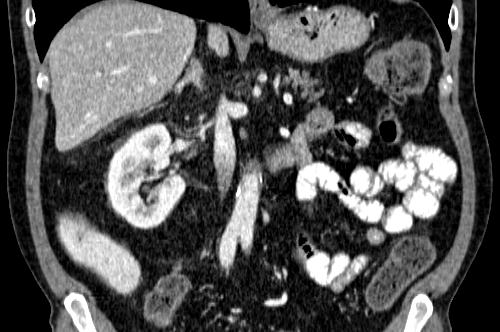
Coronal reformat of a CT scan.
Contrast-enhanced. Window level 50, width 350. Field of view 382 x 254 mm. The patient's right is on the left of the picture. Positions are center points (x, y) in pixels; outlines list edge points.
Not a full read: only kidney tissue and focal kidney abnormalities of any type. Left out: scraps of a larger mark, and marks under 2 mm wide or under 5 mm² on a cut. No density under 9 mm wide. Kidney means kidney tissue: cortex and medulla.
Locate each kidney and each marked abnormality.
Right kidney tissue: outline (149, 126) (165, 126) (170, 134) (170, 157) (169, 164) (163, 173) (158, 173) (155, 169) (150, 168) (148, 168) (145, 171) (145, 177) (144, 180) (141, 182) (139, 190) (141, 197) (144, 200) (147, 200) (150, 196) (152, 196) (157, 191) (158, 187) (165, 180) (166, 177) (169, 175) (170, 171) (175, 171) (182, 177) (184, 181) (184, 192) (164, 222) (151, 230) (141, 230) (139, 228) (134, 228) (116, 212) (111, 204) (109, 190) (107, 188) (107, 181) (109, 179) (111, 161) (115, 153) (133, 134) (136, 134). No left kidney on this image.
No lesion is recorded in the right kidney on this cut.